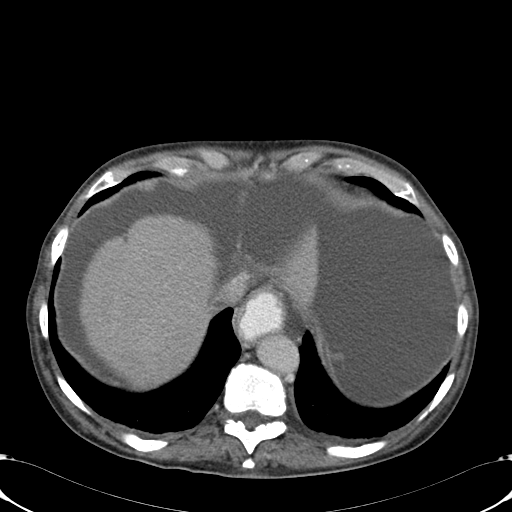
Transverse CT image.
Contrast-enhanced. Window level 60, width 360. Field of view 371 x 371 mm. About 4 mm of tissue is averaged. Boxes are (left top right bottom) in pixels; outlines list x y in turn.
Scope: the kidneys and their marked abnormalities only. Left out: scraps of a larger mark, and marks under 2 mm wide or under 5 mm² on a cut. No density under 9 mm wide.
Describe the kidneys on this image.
No kidney is on this slice, which lies about 8 cm above the level of the kidneys.